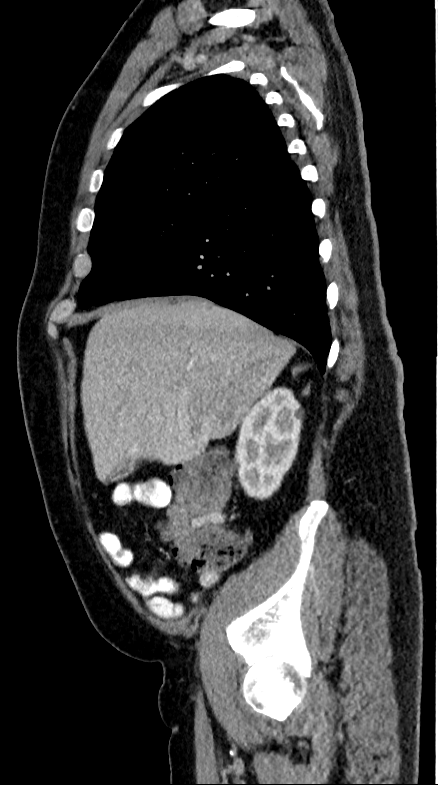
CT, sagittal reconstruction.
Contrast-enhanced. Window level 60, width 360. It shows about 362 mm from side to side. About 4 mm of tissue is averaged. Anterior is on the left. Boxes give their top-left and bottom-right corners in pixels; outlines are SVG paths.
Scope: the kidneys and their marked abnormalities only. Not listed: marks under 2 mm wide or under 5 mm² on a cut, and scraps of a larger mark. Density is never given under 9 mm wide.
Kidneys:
Right kidney tissue: outline M276 388L289 389L301 406V409L297 410L295 413V416L302 421L299 447L296 451L293 461L276 491L266 499L256 500L244 491L239 478L237 459L238 432L241 422L250 409L263 396Z.
| Finding and side | Description | Size on this cut | Attenuation | Position |
|---|---|---|---|---|
| focal abnormality, right kidney | posterior part | 10 mm | - | x1=293 y1=407 x2=306 y2=421 |